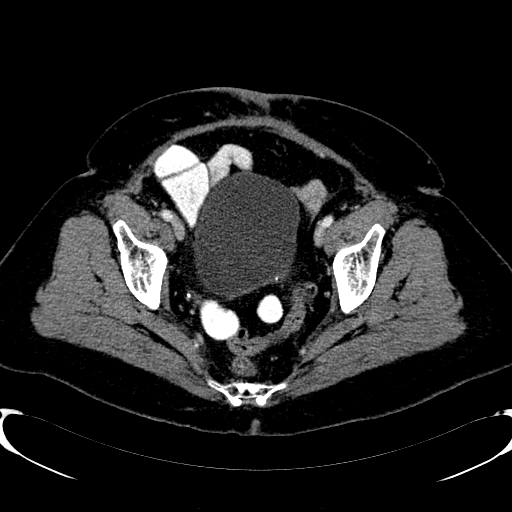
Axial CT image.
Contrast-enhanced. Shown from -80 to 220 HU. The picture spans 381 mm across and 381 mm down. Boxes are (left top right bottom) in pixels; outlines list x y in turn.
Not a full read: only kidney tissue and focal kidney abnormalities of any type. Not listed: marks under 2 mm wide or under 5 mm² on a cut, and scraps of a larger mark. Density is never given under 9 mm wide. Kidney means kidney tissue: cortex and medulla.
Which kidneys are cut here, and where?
This slice is about 13 cm below the level of the kidneys and shows no kidney.
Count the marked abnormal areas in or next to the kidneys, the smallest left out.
None.